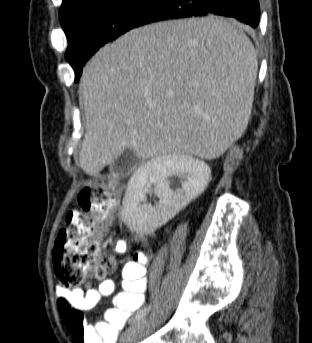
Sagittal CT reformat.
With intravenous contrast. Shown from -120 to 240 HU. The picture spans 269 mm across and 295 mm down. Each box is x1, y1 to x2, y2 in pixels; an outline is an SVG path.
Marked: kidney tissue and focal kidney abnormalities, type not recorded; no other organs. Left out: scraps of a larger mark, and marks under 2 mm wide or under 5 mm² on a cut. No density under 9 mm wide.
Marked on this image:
Right kidney tissue: x1=119 y1=151 x2=213 y2=239.
No abnormality is recorded in the right kidney on this cut.